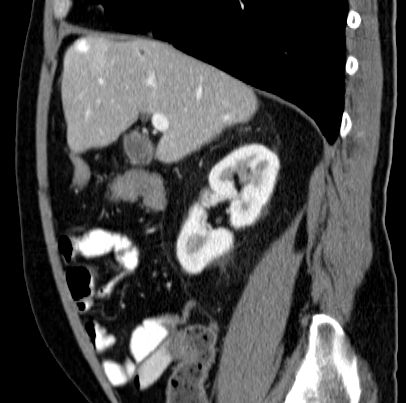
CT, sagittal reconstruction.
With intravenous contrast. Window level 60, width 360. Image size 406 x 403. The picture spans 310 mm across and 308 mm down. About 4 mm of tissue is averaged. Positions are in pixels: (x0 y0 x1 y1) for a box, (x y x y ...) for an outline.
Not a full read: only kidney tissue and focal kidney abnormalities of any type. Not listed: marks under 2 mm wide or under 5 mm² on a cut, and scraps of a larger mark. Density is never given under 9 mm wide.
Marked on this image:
Right kidney tissue: in two parts, outline (197 204 202 206 206 205 204 208 205 216 203 219 207 222 207 224 215 230 218 228 227 229 233 237 233 245 226 253 211 261 200 273 188 274 184 271 179 262 176 246 183 226 190 216 193 207) and outline (249 143 262 143 270 151 272 151 277 156 278 170 272 195 260 214 259 218 251 225 242 226 239 228 235 227 231 221 229 210 230 200 228 198 221 198 213 194 208 178 213 167 222 159 224 159 226 156 238 148).